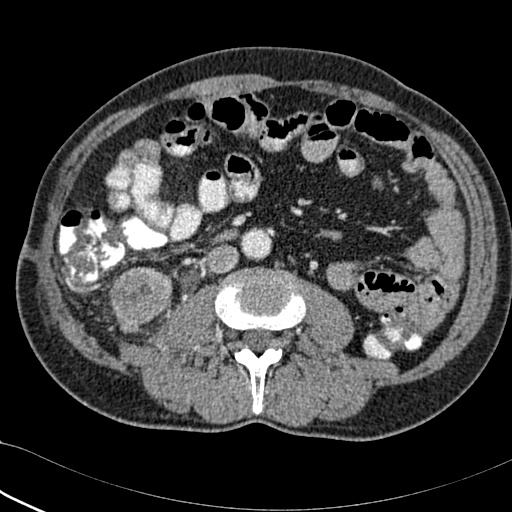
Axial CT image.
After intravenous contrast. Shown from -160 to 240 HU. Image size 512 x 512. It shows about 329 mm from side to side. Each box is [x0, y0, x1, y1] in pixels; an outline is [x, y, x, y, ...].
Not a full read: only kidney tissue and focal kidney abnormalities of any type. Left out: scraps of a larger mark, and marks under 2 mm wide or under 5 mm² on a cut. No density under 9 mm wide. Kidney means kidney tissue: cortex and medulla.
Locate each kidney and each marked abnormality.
No right kidney tissue is outlined on this cut, only the abnormality. No left kidney on this image.
4.2 x 3.4 cm abnormality of the right kidney, outline [132, 268, 145, 268, 155, 272, 160, 272, 164, 277, 166, 277, 169, 280, 171, 285, 171, 291, 168, 295, 170, 297, 168, 298, 167, 303, 165, 304, 166, 306, 155, 317, 152, 317, 152, 319, 148, 320, 150, 321, 145, 321, 142, 322, 145, 324, 127, 325, 123, 324, 121, 321, 118, 321, 120, 319, 116, 317, 114, 307, 112, 307, 111, 304, 112, 289, 114, 285, 123, 273]; mean about 65 HU.